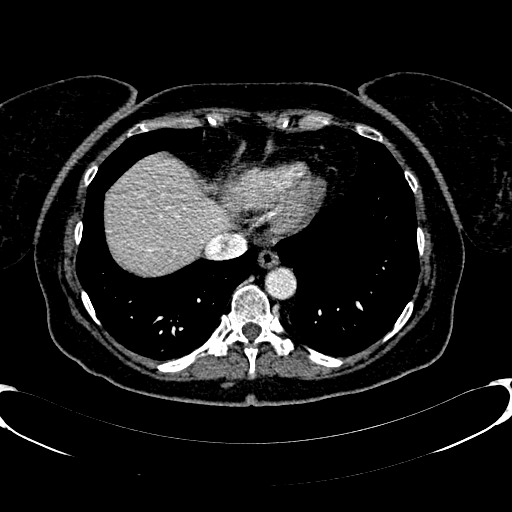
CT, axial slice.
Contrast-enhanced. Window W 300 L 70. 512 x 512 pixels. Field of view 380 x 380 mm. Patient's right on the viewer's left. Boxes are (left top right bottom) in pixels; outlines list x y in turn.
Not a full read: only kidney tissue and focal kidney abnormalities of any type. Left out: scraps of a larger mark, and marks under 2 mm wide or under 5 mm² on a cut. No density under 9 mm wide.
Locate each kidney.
The slice lies above the level of the kidney, by about 7 cm; no kidney tissue is cut.
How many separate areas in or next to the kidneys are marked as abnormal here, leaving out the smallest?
None.